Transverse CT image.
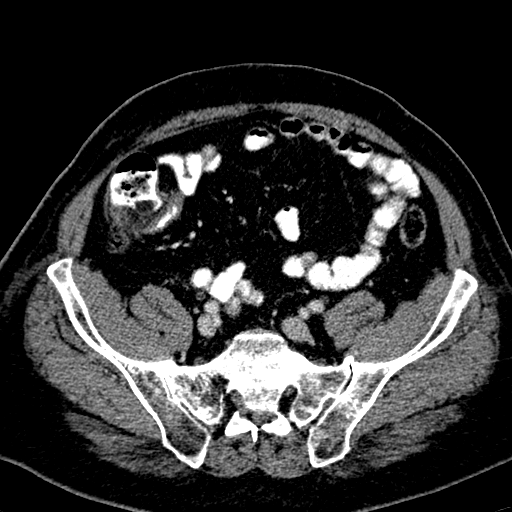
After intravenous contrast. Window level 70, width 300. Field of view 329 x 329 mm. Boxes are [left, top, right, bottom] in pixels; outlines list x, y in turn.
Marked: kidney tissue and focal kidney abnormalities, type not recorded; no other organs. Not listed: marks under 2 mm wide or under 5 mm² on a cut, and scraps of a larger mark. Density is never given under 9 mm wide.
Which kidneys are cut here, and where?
No kidney is on this slice, which lies about 7 cm below the level of the kidneys.
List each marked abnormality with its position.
None.